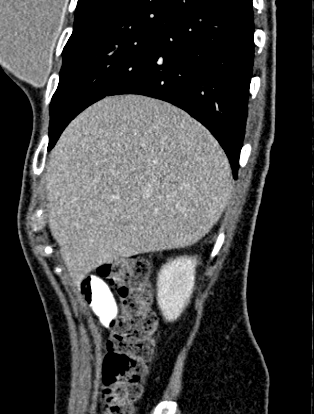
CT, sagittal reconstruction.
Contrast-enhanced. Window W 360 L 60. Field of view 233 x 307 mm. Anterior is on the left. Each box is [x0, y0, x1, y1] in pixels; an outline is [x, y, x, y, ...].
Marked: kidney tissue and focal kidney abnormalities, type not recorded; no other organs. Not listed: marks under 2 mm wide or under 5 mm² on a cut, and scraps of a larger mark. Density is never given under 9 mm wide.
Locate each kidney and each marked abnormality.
The right renal parenchyma is at [155, 254, 199, 322].
No focal abnormality is marked in the right kidney on this image.